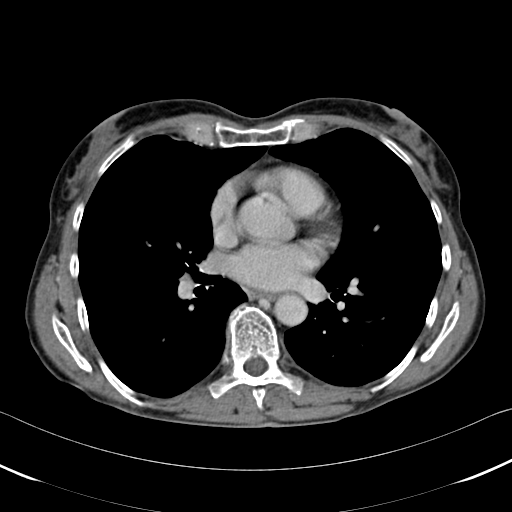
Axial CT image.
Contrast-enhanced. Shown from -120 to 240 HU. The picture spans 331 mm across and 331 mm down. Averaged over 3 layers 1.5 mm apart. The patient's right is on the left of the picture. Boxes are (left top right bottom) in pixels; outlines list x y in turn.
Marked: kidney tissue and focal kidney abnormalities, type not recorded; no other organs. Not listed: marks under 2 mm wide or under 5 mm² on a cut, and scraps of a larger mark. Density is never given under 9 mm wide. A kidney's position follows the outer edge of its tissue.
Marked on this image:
This slice is about 12 cm above the level of the kidneys and shows no kidney.